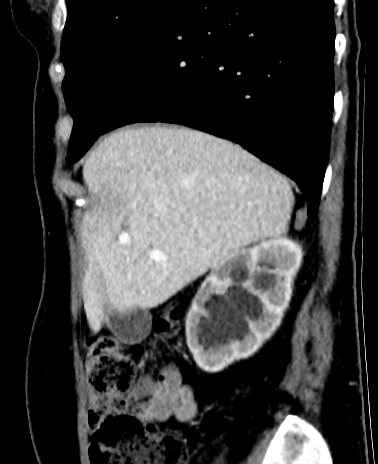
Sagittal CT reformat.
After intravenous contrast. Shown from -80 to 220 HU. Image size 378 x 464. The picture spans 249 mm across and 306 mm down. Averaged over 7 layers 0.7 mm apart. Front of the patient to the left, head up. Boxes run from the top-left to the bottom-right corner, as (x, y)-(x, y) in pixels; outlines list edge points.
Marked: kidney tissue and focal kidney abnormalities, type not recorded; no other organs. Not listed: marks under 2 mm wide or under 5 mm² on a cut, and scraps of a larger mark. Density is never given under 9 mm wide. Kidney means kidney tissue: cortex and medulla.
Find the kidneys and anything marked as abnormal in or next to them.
Right kidney (184, 236)-(305, 375).
No focal abnormality is marked in the right kidney on this image.